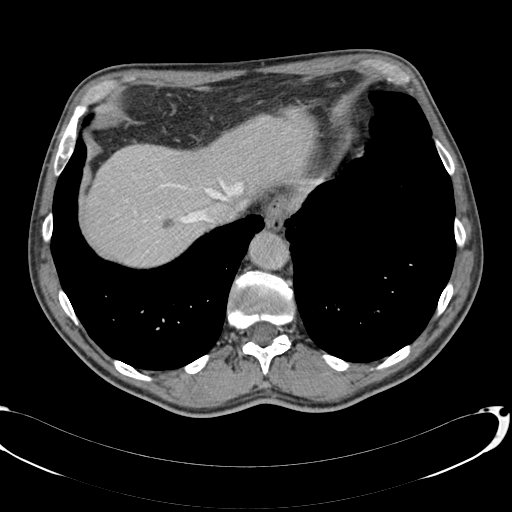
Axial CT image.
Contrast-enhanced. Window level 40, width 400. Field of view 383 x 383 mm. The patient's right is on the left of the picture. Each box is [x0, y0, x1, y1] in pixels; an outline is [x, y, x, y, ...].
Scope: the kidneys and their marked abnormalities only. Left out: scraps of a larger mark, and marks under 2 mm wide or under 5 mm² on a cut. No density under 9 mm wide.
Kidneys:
No kidney is on this slice, which lies roughly 4 cm above the level of the kidneys.